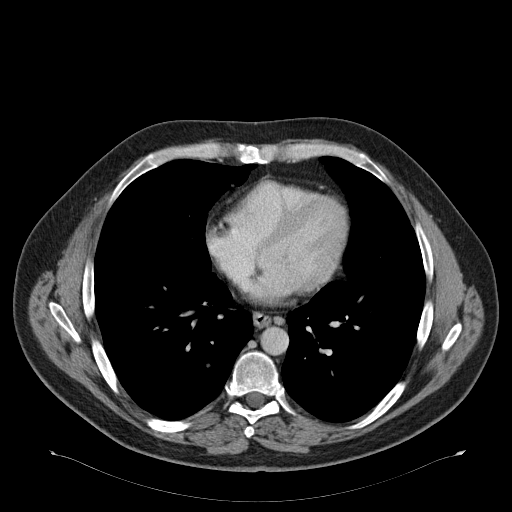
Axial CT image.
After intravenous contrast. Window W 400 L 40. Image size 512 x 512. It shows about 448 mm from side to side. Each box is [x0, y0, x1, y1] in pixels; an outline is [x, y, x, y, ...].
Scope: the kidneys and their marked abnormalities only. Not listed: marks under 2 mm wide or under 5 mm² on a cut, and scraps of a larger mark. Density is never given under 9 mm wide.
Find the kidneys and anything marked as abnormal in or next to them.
The slice lies above the level of the kidneys, by about 11 cm; no kidney tissue is cut.